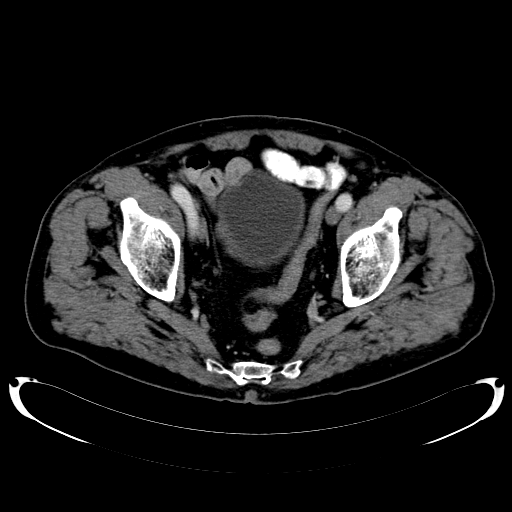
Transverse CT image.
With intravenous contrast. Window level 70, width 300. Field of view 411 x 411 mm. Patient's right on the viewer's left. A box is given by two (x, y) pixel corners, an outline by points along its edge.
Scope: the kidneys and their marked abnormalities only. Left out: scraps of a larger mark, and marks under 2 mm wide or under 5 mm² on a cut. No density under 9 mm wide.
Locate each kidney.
This slice is roughly 12 cm below the level of the kidneys and shows no kidney.
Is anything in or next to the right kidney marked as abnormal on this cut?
No.
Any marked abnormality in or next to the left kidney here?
No.